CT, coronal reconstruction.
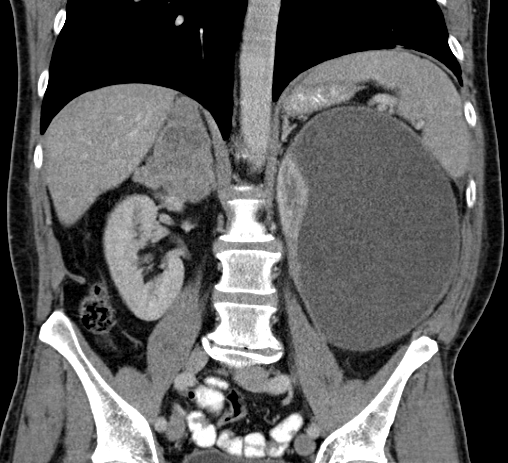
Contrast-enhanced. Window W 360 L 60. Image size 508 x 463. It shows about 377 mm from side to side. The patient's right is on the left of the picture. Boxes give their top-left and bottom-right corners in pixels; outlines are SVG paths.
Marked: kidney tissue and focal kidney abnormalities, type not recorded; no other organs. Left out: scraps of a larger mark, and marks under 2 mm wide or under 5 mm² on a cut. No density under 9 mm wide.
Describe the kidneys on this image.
Right kidney tissue: in two parts, outline M136 196L149 198L157 209V215L153 227L146 232L141 231L138 227L137 228L144 241V244L138 251V253L142 257L140 267L144 275L143 282L146 283L158 274L163 258L169 252L176 253L180 258L184 269L183 284L179 291L166 311L158 319L154 321L143 320L133 313L111 276L107 257L105 254V233L108 225L109 216L120 203L131 197Z and x1=160 y1=191 x2=186 y2=211. Left kidney tissue: outline M292 144L293 149L290 156L298 168L307 197L305 213L299 225L297 237V248L301 258V268L298 278L301 284V290L307 301L306 304L302 302L297 293L293 275L286 254L284 230L279 215L277 197V180L282 168L285 153Z.
181 by 123 mm focal abnormality of the left kidney, outline M340 107H368L380 111L400 122L414 133L427 148L447 182L456 203L459 217L457 259L449 288L442 300L435 309L427 316L425 320L403 336L391 344L367 350L342 348L330 344L319 335L316 330L314 322L305 307L307 302L302 294L301 285L298 279L301 266V260L297 249L298 227L305 212L307 198L301 177L290 155L293 148L294 139L314 117L324 111Z; about 15 HU inside, near water density.
No focal abnormality is marked in the right kidney on this image.